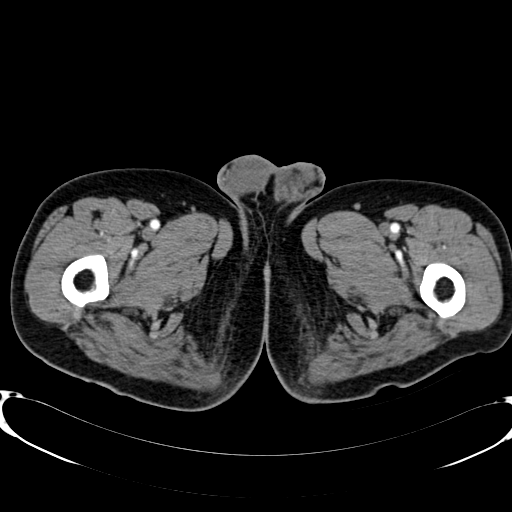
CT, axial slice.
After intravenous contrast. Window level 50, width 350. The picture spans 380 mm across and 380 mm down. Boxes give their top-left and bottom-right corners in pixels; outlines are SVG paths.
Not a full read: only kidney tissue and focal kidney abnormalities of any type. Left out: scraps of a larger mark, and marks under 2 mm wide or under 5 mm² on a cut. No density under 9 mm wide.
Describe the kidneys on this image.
This slice is roughly 29 cm below the level of the kidneys and shows no kidney.